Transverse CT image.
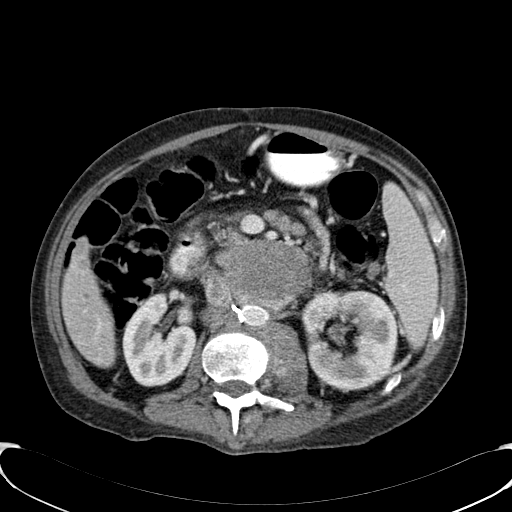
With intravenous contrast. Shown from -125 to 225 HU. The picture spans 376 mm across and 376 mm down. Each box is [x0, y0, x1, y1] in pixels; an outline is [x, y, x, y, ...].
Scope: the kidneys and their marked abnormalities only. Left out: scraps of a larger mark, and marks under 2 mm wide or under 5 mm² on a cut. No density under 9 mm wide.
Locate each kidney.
Right kidney tissue: in two parts, outline [159, 294, 164, 295, 165, 297, 166, 309, 165, 312, 161, 315, 158, 323, 155, 325, 153, 332, 155, 334, 161, 334, 160, 339, 165, 343, 168, 340, 167, 335, 173, 328, 177, 329, 186, 325, 191, 328, 195, 335, 195, 345, 187, 366, 180, 374, 162, 384, 145, 386, 137, 381, 130, 370, 123, 351, 123, 339, 127, 326, 132, 317, 151, 298] and [175, 307, 194, 325], at the level of its middle third. Left kidney [301, 289, 398, 390].
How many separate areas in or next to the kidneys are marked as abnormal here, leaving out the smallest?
None.
No focal abnormality is marked in either kidney on this image.